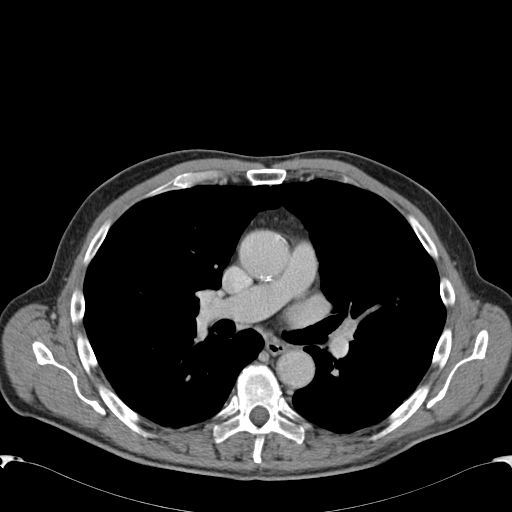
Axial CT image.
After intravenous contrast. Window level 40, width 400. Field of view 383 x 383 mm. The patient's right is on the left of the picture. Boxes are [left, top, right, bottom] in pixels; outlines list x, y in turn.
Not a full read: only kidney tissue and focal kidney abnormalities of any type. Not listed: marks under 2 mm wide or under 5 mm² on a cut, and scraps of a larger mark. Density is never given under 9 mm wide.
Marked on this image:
No kidney is on this slice, which lies about 13 cm above the level of the kidneys.